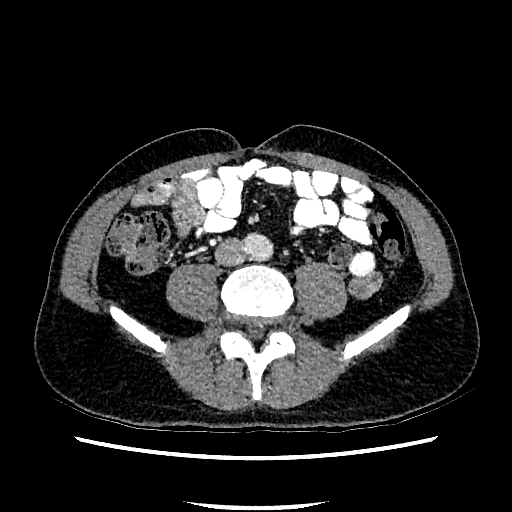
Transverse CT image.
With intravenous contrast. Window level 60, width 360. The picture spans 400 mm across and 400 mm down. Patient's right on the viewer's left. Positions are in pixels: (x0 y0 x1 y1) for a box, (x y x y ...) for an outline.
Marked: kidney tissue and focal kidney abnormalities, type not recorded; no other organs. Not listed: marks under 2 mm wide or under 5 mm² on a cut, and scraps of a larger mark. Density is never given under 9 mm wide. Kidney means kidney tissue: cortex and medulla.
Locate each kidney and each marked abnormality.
The slice lies below the level of the kidneys, by roughly 5 cm; no kidney tissue is cut.